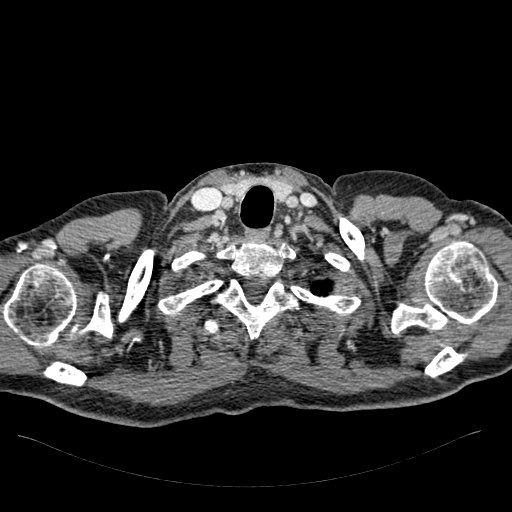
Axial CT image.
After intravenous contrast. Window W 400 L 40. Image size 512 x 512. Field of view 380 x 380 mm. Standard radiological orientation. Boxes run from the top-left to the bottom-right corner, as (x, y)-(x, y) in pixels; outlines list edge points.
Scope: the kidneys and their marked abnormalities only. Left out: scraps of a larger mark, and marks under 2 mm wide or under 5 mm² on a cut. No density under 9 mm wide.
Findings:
The slice lies above the level of the kidneys, by roughly 26 cm; no kidney tissue is cut.